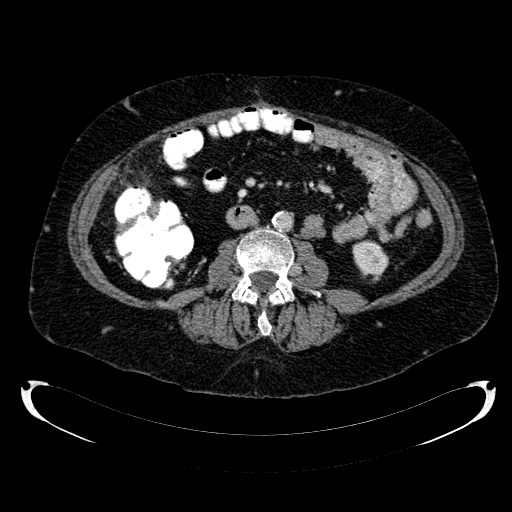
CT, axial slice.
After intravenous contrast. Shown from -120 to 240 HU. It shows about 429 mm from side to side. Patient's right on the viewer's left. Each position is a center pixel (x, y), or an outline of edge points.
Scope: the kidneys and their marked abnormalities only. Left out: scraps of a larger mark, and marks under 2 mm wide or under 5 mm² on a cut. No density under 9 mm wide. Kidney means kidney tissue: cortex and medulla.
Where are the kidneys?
The right kidney is not seen on this cut. Left kidney tissue: outline (369, 240) (378, 243) (389, 257) (389, 265) (387, 269) (383, 273) (381, 279) (376, 283) (369, 282) (372, 277) (371, 276) (369, 276) (365, 280) (360, 278) (358, 268) (354, 264) (352, 253) (352, 248) (356, 243), at the level of its lower pole.
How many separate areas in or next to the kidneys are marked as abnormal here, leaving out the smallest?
None to list on this cut.